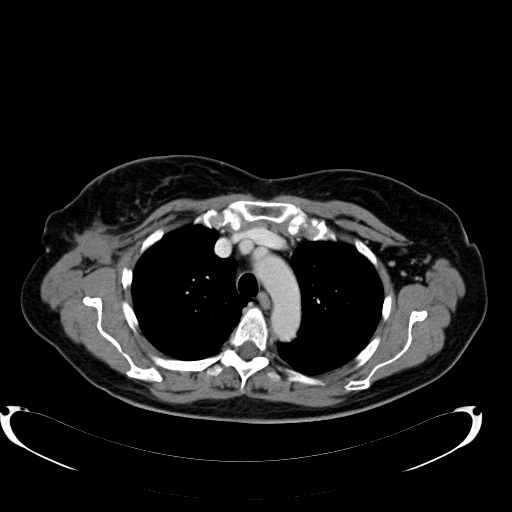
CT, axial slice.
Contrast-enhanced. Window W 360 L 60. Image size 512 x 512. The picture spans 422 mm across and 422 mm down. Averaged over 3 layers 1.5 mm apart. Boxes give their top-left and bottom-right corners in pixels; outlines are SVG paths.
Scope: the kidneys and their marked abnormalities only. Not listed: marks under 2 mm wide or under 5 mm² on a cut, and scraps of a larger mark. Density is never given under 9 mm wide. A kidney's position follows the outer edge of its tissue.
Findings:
No kidney is on this slice, which lies roughly 18 cm above the level of the kidneys.